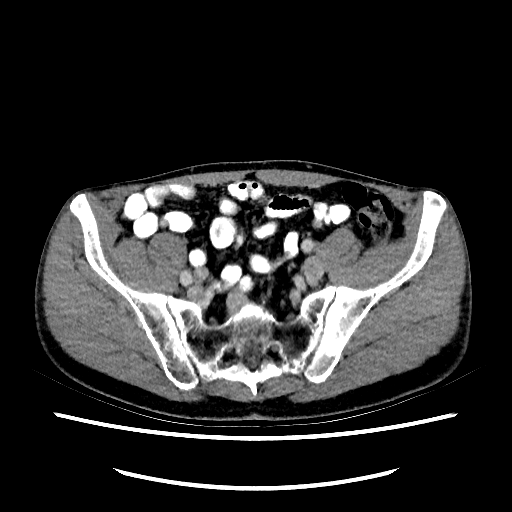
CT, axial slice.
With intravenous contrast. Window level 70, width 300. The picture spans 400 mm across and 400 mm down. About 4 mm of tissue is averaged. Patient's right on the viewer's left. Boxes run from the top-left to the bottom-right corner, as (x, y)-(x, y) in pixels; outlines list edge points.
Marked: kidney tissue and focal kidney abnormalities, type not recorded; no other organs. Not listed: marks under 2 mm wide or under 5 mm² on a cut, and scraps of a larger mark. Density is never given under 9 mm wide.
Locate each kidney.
This slice is about 11 cm below the level of the kidneys and shows no kidney.
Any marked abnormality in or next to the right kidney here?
No.
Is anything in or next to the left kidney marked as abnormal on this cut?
No.